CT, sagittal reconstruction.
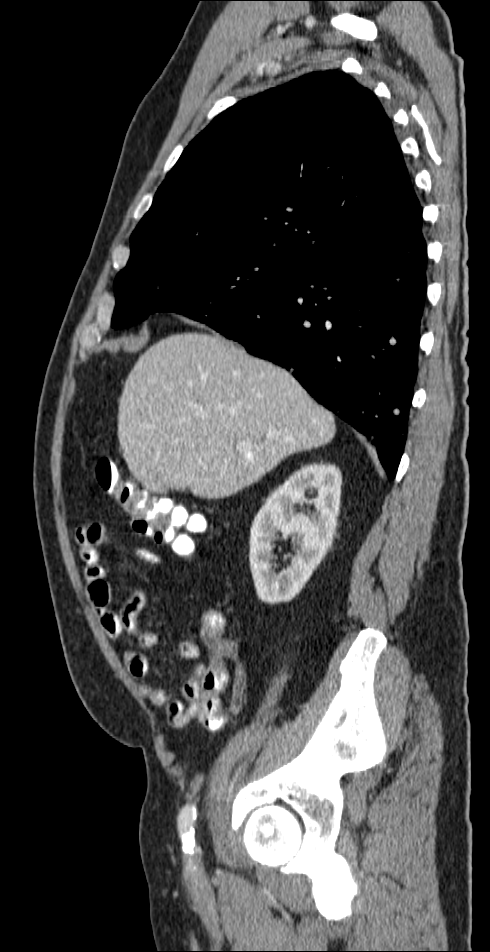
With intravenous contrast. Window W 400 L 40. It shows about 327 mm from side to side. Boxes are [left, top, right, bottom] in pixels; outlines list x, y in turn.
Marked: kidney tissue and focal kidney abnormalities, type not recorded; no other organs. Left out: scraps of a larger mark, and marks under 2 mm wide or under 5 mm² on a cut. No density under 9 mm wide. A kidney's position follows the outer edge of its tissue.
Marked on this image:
Right kidney [248, 460, 344, 606].
No focal abnormality is marked in the right kidney on this image.